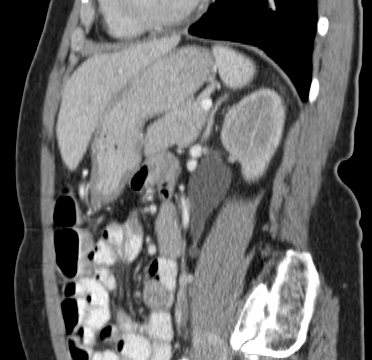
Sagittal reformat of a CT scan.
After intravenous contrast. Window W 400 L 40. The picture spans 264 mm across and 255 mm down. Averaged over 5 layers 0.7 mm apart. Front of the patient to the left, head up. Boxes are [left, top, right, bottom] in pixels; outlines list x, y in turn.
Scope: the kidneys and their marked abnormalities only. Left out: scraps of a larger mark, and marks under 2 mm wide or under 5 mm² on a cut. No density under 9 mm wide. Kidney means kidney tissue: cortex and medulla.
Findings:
Left kidney tissue: outline [257, 89, 273, 89, 282, 99, 285, 110, 285, 117, 282, 127, 283, 135, 264, 174, 255, 180, 247, 180, 243, 177, 242, 168, 239, 162, 225, 148, 221, 139, 221, 132, 228, 111, 243, 97, 247, 96, 250, 93, 254, 93].
No focal abnormality is marked in the left kidney on this image.